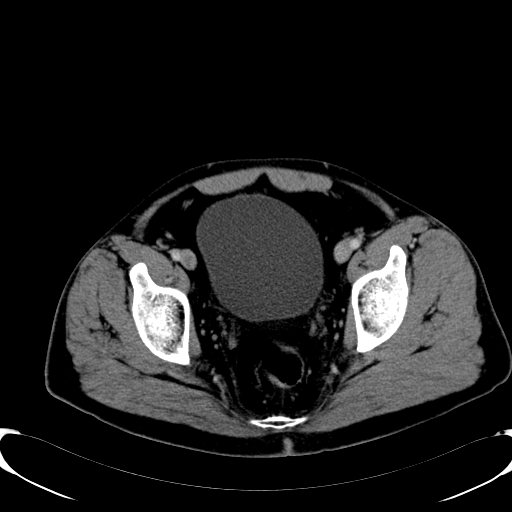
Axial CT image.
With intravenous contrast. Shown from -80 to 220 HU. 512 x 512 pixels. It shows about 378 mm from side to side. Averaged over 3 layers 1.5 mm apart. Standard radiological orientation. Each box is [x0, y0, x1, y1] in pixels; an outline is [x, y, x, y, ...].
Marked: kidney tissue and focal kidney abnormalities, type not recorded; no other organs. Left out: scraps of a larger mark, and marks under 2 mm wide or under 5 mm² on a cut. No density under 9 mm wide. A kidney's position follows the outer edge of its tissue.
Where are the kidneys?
The slice lies below the level of the kidney, by about 12 cm; no kidney tissue is cut.
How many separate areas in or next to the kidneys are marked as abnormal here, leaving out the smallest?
None.